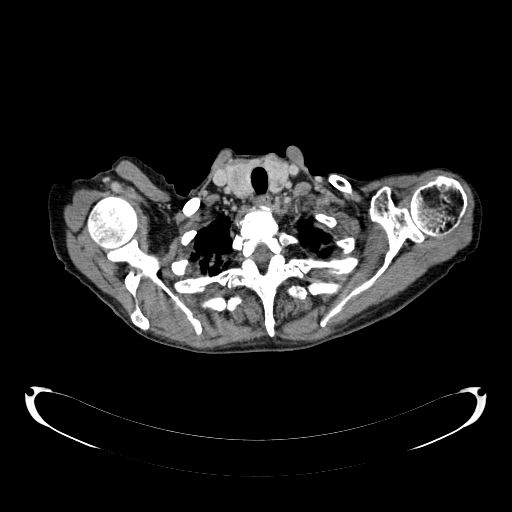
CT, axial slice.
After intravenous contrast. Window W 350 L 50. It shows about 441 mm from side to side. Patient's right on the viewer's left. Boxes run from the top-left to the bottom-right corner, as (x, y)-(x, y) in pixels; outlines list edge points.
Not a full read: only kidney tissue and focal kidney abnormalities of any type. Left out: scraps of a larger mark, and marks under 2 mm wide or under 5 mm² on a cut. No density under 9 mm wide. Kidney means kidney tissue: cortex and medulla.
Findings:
No kidney is on this slice, which lies roughly 21 cm above the level of the kidneys.